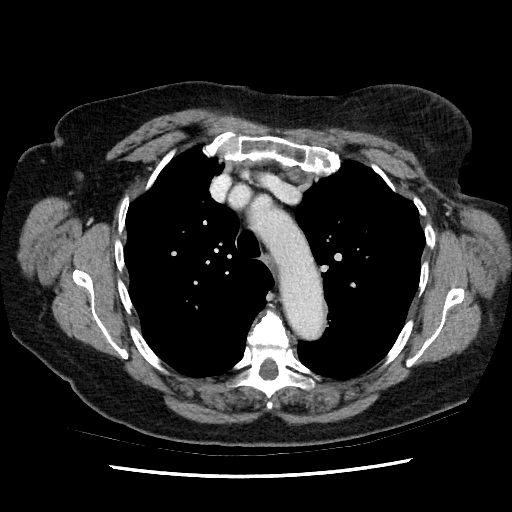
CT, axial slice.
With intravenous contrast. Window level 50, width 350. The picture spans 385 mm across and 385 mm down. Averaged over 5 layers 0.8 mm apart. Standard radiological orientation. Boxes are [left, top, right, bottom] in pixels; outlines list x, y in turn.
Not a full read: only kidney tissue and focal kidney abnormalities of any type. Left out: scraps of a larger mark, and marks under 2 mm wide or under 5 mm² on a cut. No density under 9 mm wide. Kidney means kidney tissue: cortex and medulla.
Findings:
The slice lies above the level of the kidneys, by about 14 cm; no kidney tissue is cut.